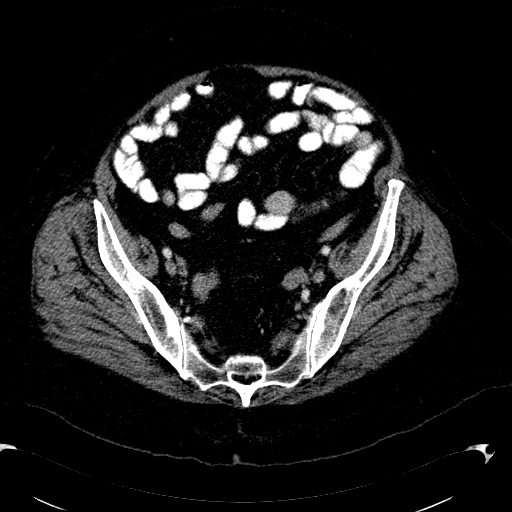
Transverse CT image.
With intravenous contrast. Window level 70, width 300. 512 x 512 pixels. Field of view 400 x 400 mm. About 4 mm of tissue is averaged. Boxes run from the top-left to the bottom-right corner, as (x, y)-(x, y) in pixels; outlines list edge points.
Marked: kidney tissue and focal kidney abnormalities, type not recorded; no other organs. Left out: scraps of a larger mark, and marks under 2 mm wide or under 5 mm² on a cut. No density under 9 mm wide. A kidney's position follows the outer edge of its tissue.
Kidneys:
No kidney is on this slice, which lies about 11 cm below the level of the kidneys.